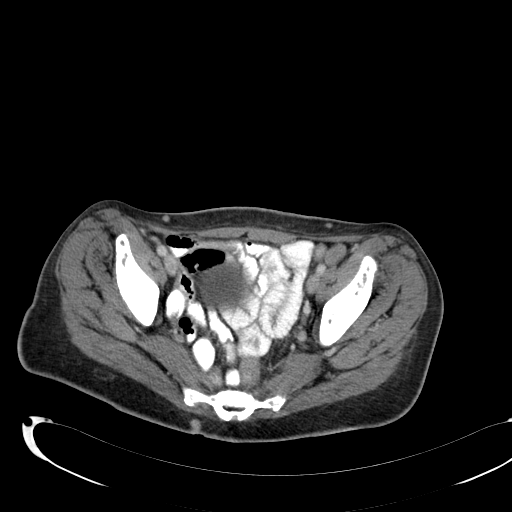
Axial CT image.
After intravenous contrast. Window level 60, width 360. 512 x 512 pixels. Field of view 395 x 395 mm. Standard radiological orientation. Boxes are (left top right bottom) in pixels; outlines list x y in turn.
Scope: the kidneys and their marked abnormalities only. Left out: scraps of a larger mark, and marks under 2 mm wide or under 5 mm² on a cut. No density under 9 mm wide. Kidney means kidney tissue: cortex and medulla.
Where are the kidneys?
This slice is roughly 9 cm below the level of the kidneys and shows no kidney.
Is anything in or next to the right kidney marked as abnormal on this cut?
No.
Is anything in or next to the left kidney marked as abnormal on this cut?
No.